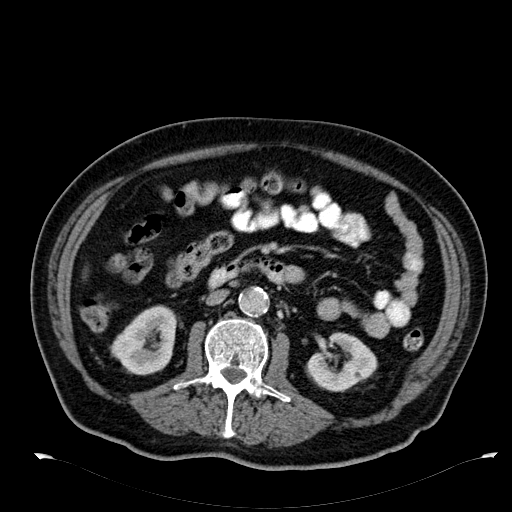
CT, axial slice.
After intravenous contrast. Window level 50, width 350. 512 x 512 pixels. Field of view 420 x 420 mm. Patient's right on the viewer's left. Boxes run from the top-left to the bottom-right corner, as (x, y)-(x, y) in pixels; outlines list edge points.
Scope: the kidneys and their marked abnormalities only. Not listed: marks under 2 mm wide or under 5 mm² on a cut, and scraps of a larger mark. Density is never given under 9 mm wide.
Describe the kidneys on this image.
The right renal parenchyma is at (110, 304)-(179, 376). The left renal parenchyma is at (305, 331)-(379, 393).
- 7 x 5 mm lesion of the left kidney, posterolateral part, at (353, 370)-(363, 379).
No lesion is recorded in the right kidney on this cut.